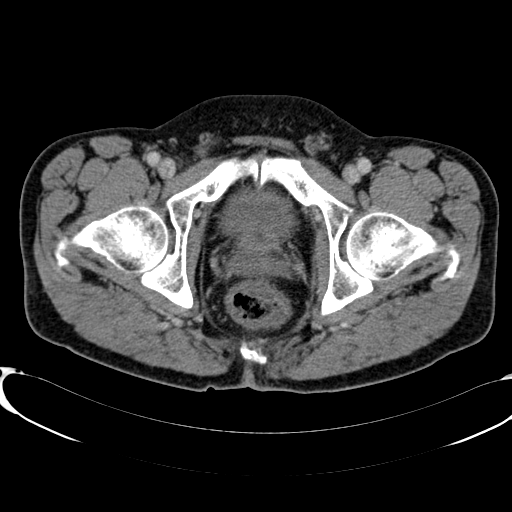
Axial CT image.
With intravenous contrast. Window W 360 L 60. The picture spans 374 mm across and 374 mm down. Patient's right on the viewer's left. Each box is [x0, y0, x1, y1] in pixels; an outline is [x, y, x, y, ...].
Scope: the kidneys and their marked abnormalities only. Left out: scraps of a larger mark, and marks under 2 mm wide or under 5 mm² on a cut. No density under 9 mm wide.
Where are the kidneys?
No kidney is on this slice, which lies roughly 20 cm below the level of the kidneys.
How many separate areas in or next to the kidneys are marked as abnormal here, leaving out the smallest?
None.